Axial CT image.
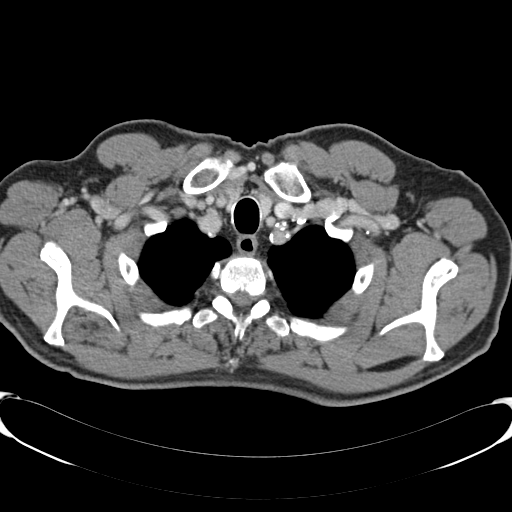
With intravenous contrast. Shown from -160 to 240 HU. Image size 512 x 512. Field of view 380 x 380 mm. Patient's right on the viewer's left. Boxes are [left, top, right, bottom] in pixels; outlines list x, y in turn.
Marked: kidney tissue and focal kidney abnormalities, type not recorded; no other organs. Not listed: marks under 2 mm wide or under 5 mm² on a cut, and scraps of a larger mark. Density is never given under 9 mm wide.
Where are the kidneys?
This slice is roughly 26 cm above the level of the kidneys and shows no kidney.
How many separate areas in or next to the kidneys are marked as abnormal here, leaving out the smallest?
None.